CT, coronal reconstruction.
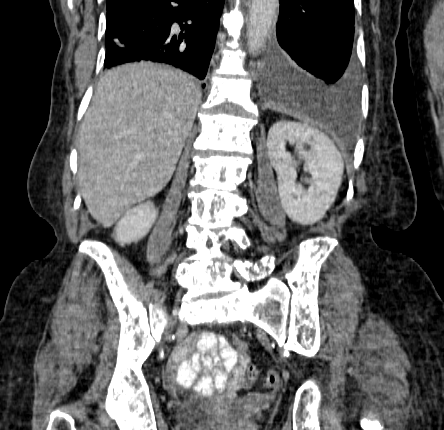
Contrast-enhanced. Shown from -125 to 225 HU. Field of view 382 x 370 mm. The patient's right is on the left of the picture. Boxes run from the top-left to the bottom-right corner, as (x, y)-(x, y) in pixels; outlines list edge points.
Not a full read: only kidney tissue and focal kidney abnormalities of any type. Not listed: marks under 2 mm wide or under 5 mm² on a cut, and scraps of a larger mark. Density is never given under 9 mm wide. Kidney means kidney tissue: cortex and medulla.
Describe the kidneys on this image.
The right renal parenchyma is at (112, 198)-(159, 246). Left kidney tissue: (265, 118)-(346, 227).
Abnormality of the left kidney, at (292, 194)-(299, 201); under 5 mm on this cut. 9 x 8 mm abnormality of the left kidney, at (301, 142)-(313, 153).
The right kidney shows no marked abnormality here.